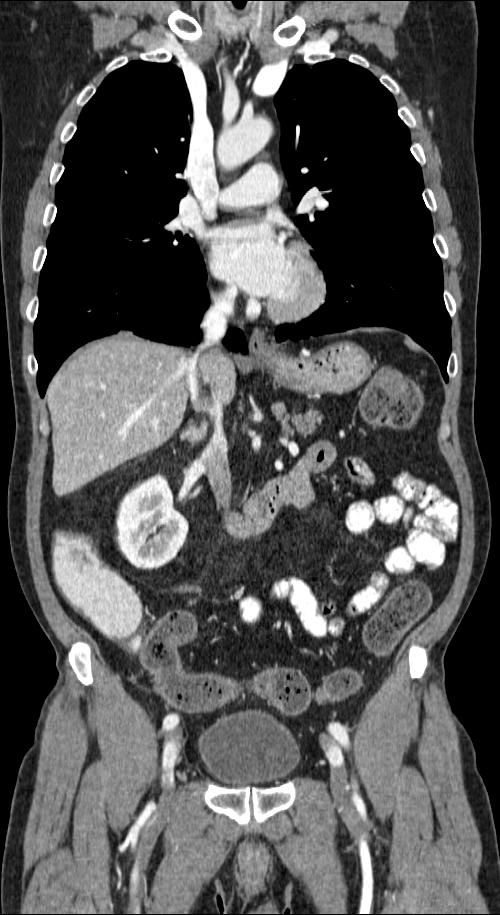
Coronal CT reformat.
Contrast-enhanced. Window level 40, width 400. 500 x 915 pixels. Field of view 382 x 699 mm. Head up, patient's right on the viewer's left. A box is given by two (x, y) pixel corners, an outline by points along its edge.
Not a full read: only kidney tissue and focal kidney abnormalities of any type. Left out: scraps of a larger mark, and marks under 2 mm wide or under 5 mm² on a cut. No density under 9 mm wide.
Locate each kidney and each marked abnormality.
The right renal parenchyma is at (114, 473)-(191, 572). No left kidney on this image.
The right kidney shows no marked abnormality here.